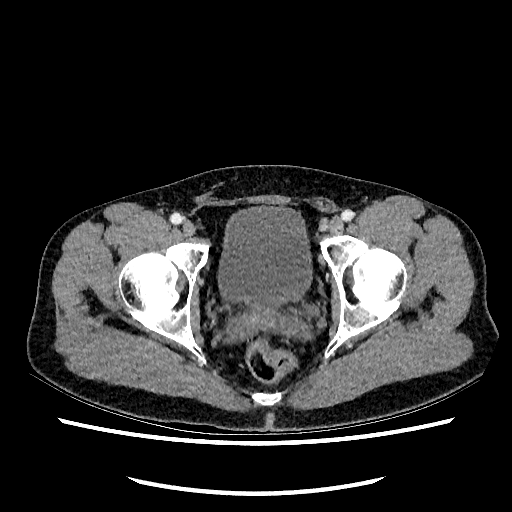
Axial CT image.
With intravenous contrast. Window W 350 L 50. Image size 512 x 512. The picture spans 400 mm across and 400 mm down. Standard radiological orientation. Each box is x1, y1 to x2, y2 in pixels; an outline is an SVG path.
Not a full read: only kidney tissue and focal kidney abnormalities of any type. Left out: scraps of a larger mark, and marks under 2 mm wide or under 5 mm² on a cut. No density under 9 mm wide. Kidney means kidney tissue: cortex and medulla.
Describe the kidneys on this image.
No kidney is on this slice, which lies about 18 cm below the level of the kidneys.